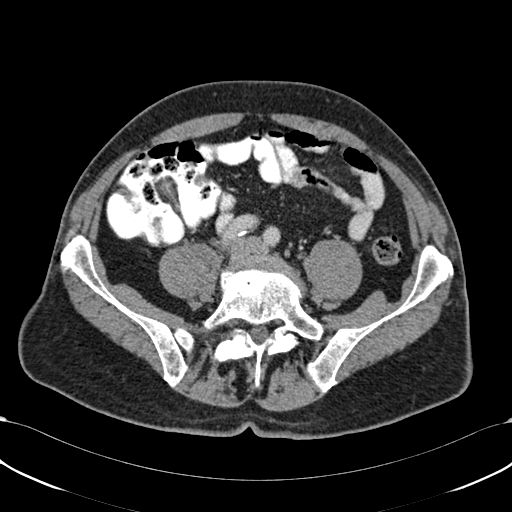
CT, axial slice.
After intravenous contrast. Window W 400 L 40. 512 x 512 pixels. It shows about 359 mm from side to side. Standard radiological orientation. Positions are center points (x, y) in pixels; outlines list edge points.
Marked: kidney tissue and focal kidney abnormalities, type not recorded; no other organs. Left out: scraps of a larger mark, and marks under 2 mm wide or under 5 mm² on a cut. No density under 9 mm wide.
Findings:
No kidney is on this slice, which lies about 4 cm below the level of the kidneys.